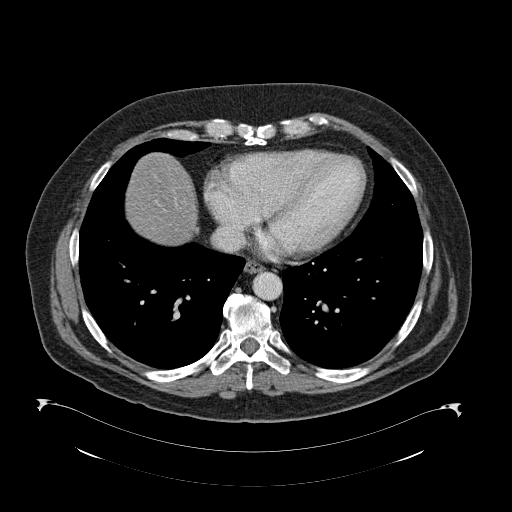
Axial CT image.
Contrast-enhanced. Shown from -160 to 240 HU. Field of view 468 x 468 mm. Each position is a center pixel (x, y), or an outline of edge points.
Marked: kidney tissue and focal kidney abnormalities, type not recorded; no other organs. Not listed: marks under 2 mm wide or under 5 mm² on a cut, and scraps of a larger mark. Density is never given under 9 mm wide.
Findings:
This slice is about 8 cm above the level of the kidneys and shows no kidney.